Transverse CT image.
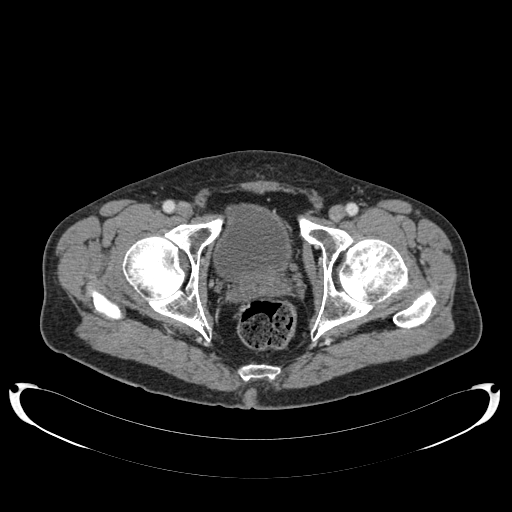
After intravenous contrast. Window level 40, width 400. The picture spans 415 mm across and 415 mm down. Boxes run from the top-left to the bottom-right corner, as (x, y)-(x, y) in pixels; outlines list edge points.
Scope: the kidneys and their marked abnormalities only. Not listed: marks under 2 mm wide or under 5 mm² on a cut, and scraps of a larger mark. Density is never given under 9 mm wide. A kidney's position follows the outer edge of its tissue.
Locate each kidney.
The slice lies below the level of the kidneys, by roughly 18 cm; no kidney tissue is cut.
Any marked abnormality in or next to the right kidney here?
No.
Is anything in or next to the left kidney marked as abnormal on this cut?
No.